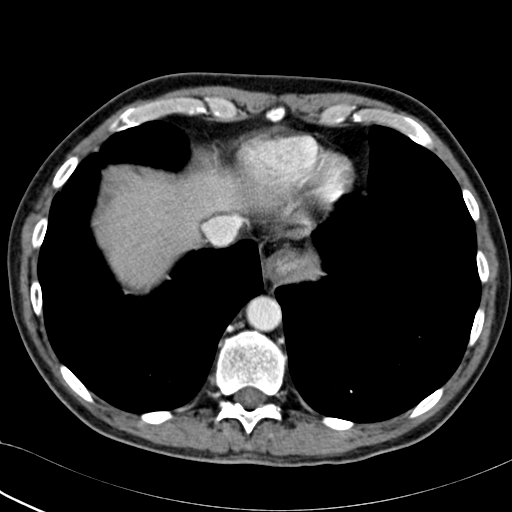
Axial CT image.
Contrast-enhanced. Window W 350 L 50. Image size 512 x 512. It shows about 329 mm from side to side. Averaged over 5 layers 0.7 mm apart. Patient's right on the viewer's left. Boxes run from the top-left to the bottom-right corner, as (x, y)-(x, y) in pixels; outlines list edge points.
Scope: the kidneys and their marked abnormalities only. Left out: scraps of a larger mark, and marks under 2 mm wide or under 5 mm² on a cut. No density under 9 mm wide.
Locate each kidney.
This slice is about 4 cm above the level of the kidney and shows no kidney.
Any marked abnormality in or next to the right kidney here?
No.
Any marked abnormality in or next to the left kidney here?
No.